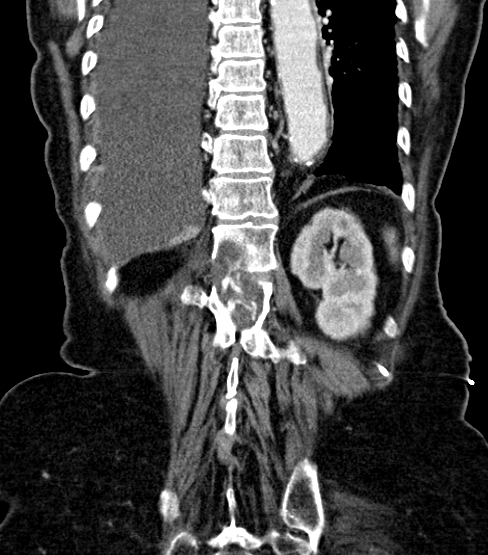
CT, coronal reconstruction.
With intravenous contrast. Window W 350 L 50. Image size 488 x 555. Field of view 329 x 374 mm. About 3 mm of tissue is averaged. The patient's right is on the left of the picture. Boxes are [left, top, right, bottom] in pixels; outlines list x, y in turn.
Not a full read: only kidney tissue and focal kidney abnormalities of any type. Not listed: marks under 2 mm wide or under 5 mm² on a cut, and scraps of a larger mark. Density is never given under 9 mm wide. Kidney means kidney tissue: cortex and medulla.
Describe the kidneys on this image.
The right kidney is not seen on this cut. Left kidney [289, 206, 379, 342].
Focal abnormality of the left kidney, upper pole, 0.7 x 0.6 cm, at [337, 218, 350, 230].